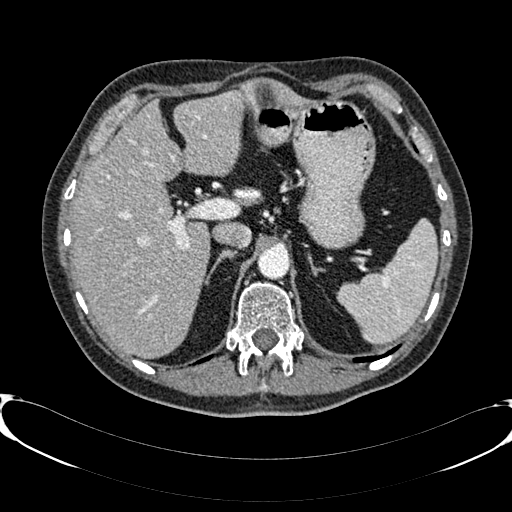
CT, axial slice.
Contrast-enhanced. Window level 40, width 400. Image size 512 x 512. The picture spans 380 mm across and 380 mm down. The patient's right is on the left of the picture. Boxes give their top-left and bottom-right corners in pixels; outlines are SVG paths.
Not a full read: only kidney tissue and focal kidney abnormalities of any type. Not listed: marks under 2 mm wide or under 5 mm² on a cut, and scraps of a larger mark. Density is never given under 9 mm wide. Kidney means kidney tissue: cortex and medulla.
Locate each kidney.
The slice lies above the level of the kidneys, by less than 3 cm; no kidney tissue is cut.
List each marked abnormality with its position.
None.